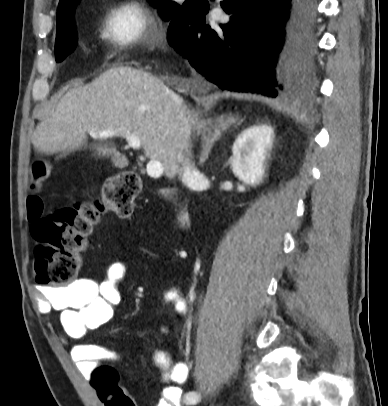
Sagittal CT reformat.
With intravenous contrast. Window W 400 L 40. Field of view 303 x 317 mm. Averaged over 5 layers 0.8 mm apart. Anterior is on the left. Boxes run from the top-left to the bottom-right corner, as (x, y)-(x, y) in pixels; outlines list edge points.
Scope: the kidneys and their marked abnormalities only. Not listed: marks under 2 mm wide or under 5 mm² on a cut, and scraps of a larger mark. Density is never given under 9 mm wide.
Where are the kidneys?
Right kidney tissue: outline (259, 125) (267, 125) (272, 129) (272, 143) (267, 152) (266, 160) (264, 163) (264, 174) (262, 180) (257, 185) (245, 185) (234, 175) (231, 168) (231, 156) (233, 154) (233, 146) (243, 131) (253, 126).
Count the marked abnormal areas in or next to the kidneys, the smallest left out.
None.
The right kidney shows no marked lesion here.